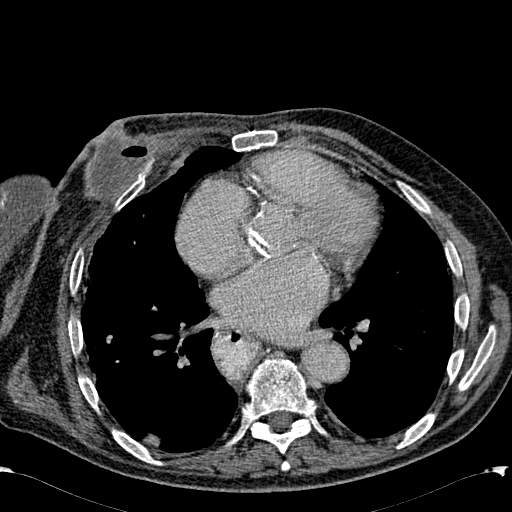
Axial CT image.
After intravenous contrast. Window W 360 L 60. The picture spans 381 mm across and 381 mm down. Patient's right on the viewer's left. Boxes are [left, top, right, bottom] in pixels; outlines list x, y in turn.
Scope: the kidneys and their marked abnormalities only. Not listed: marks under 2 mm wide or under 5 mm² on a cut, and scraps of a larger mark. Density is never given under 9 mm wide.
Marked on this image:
This slice is about 11 cm above the level of the kidneys and shows no kidney.